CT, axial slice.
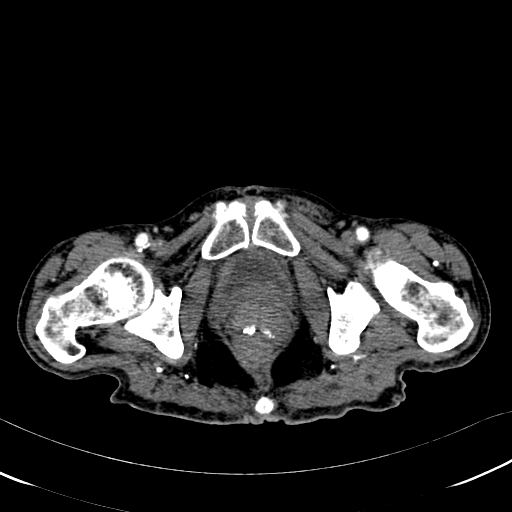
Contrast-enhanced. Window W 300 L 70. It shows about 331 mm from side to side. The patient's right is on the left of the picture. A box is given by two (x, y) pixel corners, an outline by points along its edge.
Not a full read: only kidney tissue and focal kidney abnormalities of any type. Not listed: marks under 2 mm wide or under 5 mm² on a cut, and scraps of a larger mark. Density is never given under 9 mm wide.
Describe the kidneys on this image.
This slice is roughly 21 cm below the level of the kidneys and shows no kidney.